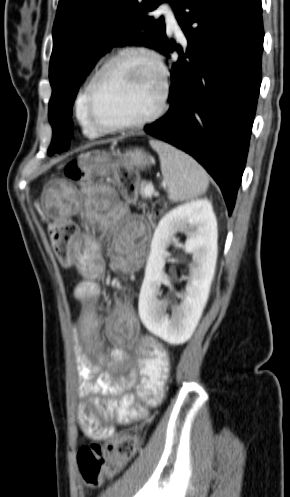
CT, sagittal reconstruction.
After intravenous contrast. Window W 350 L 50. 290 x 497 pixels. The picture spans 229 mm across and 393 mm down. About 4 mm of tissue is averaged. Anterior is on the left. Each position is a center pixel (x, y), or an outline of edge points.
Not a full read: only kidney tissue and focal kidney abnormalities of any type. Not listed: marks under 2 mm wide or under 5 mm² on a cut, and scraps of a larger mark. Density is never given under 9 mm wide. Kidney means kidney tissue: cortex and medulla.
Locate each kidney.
Left kidney tissue: outline (202, 199) (205, 199) (211, 205) (217, 223) (217, 257) (215, 270) (208, 290) (208, 295) (202, 310) (202, 314) (196, 328) (189, 339) (181, 344) (173, 344) (169, 343) (159, 336) (155, 336) (148, 330) (141, 320) (141, 316) (139, 314) (140, 291) (147, 268) (147, 262) (151, 252) (154, 233) (159, 222) (172, 209) (182, 204).
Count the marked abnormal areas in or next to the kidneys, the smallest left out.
None.
No focal lesion is recorded in the left kidney on this cut.